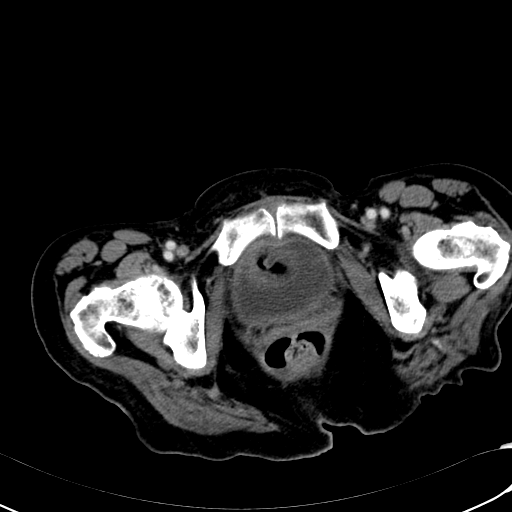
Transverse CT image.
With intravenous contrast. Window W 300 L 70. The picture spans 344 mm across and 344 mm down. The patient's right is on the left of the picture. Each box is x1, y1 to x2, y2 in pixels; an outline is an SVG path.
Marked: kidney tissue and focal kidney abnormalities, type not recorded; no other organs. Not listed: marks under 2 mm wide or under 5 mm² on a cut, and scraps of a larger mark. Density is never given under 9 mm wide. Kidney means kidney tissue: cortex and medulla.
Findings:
No kidney is on this slice, which lies roughly 18 cm below the level of the kidneys.